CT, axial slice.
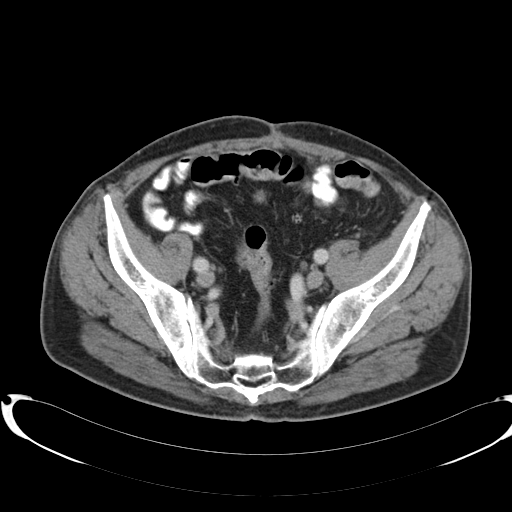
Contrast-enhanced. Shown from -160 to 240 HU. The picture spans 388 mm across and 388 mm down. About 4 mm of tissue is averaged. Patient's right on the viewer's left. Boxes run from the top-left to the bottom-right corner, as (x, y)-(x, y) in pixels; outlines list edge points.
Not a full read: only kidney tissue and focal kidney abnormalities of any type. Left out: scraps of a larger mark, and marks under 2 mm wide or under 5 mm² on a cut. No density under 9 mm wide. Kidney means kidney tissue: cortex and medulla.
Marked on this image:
No kidney is on this slice, which lies roughly 9 cm below the level of the kidneys.